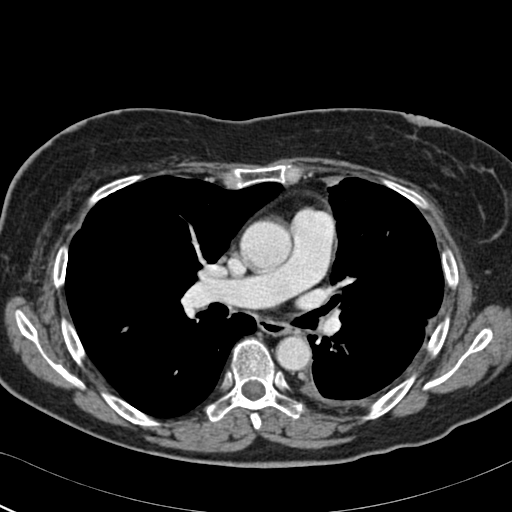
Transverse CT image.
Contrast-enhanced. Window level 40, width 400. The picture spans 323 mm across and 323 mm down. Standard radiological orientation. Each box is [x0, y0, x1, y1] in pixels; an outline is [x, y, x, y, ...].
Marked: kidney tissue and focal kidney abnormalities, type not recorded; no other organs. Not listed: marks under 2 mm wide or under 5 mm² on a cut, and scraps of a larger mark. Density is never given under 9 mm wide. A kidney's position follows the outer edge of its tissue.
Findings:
This slice is about 15 cm above the level of the kidneys and shows no kidney.